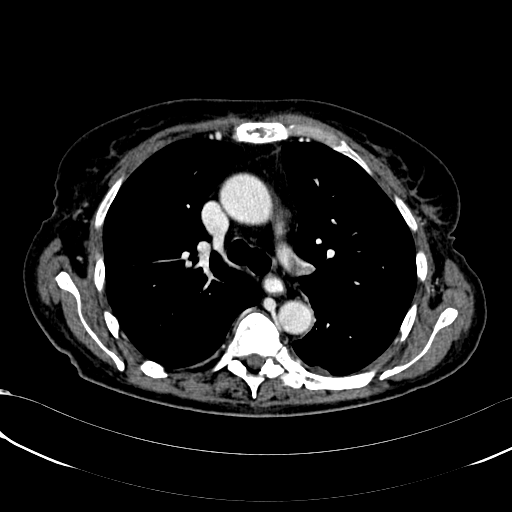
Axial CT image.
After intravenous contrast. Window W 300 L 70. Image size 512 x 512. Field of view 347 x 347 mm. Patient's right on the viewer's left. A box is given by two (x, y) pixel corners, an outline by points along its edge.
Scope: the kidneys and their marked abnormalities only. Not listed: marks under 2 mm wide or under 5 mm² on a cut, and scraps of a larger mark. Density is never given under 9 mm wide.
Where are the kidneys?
No kidney is on this slice, which lies about 14 cm above the level of the kidneys.
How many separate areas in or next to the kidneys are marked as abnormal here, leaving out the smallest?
None.